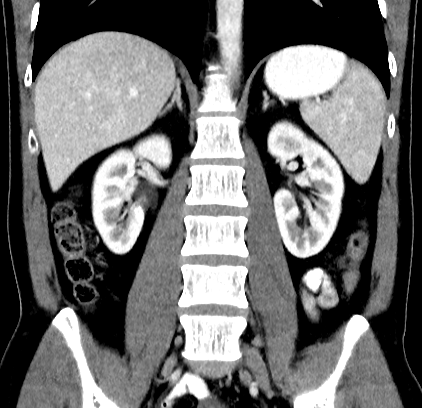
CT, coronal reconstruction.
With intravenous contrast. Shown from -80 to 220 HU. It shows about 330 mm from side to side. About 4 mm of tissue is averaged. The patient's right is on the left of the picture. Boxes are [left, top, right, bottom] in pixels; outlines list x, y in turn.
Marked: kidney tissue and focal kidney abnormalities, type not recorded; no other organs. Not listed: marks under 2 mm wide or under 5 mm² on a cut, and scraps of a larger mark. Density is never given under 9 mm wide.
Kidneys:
The right renal parenchyma is at [90, 133, 174, 257]. Left kidney tissue: [266, 120, 346, 260].
No focal abnormality is marked in either kidney on this image.